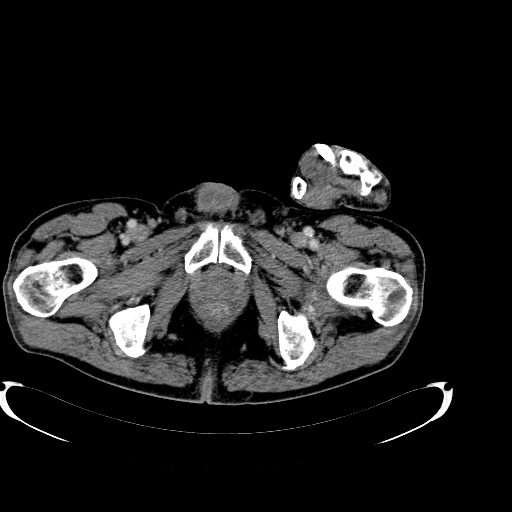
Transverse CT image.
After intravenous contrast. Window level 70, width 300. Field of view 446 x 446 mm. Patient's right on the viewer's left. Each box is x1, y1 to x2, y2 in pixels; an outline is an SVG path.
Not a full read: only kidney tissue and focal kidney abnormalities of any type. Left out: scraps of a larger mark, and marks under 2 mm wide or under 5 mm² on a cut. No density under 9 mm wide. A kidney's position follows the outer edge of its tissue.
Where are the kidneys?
The slice lies below the level of the kidneys, by roughly 19 cm; no kidney tissue is cut.
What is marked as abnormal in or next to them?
None.